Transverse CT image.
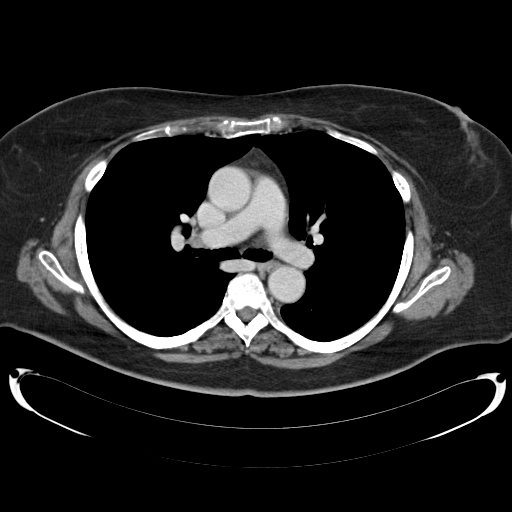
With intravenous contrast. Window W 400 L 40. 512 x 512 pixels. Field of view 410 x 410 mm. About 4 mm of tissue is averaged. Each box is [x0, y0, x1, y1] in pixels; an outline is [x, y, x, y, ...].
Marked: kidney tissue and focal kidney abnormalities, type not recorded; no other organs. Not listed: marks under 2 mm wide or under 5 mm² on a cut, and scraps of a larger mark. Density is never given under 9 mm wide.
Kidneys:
No kidney is on this slice, which lies about 21 cm above the level of the kidney.